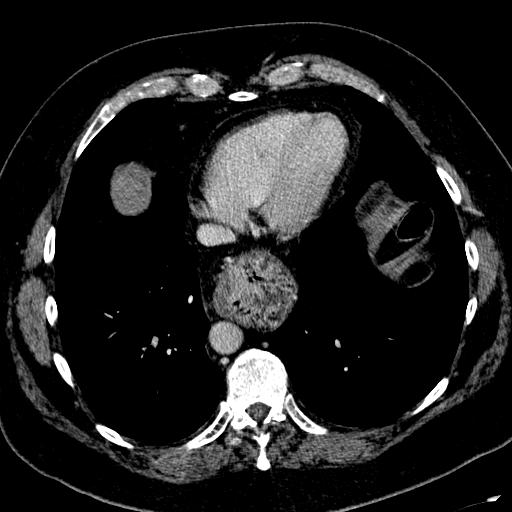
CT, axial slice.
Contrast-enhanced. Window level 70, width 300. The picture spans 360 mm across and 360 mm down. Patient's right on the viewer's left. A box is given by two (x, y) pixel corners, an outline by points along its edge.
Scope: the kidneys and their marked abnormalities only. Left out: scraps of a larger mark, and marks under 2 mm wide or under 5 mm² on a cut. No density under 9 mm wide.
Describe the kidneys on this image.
No kidney is on this slice, which lies about 7 cm above the level of the kidneys.